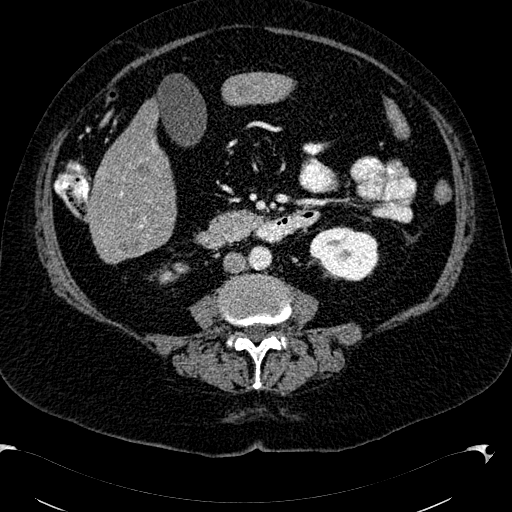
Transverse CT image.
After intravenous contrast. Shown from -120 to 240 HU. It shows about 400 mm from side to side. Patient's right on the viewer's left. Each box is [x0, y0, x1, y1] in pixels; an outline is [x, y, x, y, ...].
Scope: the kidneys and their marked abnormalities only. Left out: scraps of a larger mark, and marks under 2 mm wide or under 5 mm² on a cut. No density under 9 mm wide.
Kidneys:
Right kidney tissue: in two parts, [159, 268, 176, 284] and [172, 262, 189, 275], cut through its lower third. Left kidney [309, 226, 378, 282], cut through its lower third.
No focal abnormality is marked in either kidney on this image.